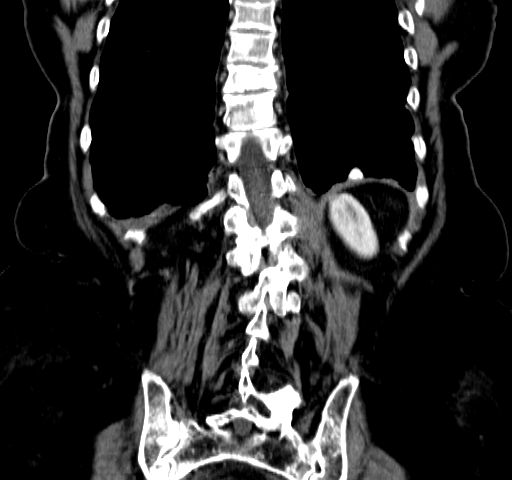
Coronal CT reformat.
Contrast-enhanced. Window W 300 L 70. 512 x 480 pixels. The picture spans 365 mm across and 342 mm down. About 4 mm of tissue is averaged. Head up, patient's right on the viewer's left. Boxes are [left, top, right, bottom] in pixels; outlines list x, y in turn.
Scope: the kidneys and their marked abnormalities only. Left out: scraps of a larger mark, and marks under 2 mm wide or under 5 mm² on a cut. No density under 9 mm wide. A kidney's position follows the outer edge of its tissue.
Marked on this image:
No right kidney on this image. Left kidney tissue: outline [342, 193, 348, 193, 355, 198, 362, 205, 369, 216, 377, 238, 377, 252, 372, 257, 363, 257, 356, 254, 345, 243, 344, 240, 335, 230, 331, 222, 331, 200, 333, 197].
No focal lesion is recorded in the left kidney on this cut.